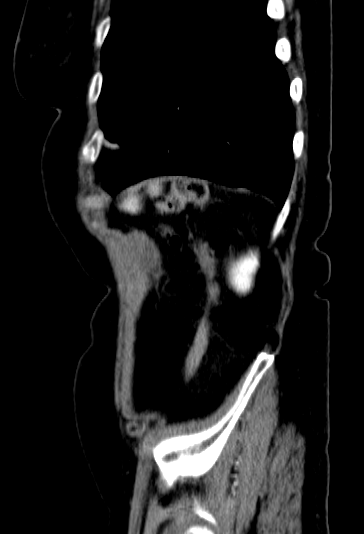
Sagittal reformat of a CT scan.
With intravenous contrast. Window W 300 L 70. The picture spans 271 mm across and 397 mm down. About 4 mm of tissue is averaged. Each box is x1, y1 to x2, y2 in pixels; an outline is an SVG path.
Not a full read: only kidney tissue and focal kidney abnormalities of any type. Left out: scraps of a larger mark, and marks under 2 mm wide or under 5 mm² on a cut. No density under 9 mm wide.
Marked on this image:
Left kidney tissue: x1=228 y1=250 x2=260 y2=294.
The left kidney shows no marked abnormality here.